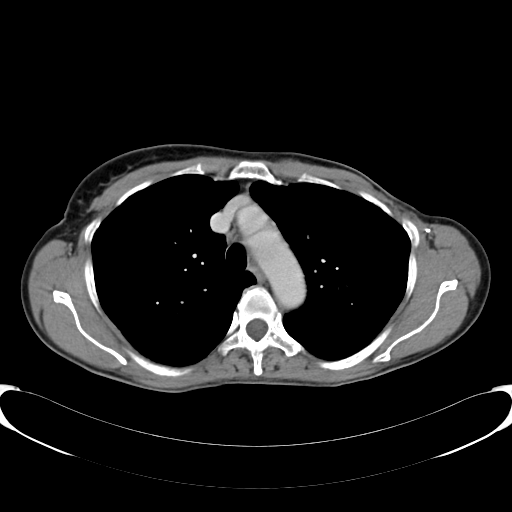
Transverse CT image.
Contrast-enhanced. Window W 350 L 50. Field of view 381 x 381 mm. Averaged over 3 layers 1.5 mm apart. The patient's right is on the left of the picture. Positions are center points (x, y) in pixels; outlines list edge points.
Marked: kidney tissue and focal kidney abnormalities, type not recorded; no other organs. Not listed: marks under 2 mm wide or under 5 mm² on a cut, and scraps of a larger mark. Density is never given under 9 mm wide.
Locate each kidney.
This slice is about 18 cm above the level of the kidneys and shows no kidney.
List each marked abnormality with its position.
None.